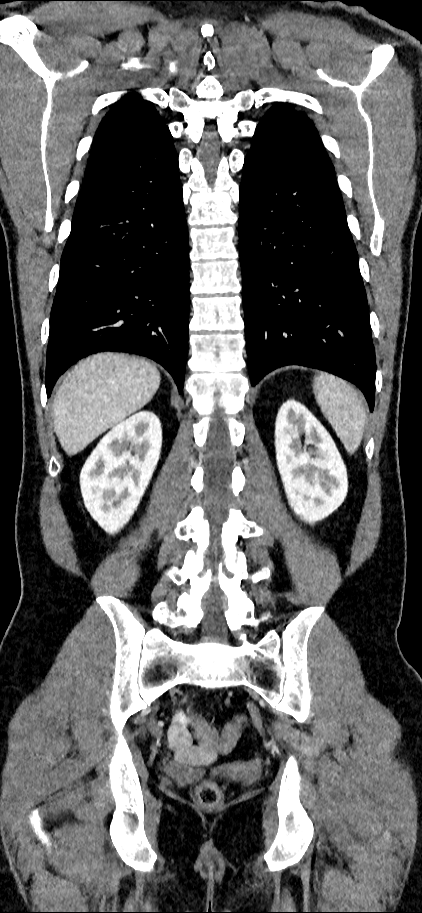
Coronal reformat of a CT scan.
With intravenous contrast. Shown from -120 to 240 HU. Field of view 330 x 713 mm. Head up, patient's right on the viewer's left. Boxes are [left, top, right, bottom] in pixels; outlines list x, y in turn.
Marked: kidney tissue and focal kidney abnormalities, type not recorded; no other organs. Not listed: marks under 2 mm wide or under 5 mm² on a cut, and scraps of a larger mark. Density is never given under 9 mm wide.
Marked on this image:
Right kidney tissue: outline [140, 411, 150, 411, 160, 418, 162, 436, 161, 447, 158, 454, 158, 463, 154, 468, 154, 472, 152, 474, 149, 484, 141, 500, 135, 508, 130, 520, 117, 534, 107, 534, 100, 528, 85, 503, 82, 487, 79, 482, 80, 473, 83, 467, 86, 465, 88, 459, 106, 434, 120, 422]. Left kidney tissue: outline [289, 399, 294, 399, 304, 405, 329, 432, 334, 444, 339, 451, 341, 458, 346, 465, 346, 471, 348, 476, 348, 488, 346, 497, 341, 505, 334, 510, 326, 519, 319, 521, 315, 524, 308, 524, 299, 520, 296, 517, 289, 503, 284, 482, 278, 469, 278, 455, 276, 453, 277, 443, 275, 429, 277, 425, 279, 410, 281, 406].
No focal abnormality is marked in either kidney on this image.